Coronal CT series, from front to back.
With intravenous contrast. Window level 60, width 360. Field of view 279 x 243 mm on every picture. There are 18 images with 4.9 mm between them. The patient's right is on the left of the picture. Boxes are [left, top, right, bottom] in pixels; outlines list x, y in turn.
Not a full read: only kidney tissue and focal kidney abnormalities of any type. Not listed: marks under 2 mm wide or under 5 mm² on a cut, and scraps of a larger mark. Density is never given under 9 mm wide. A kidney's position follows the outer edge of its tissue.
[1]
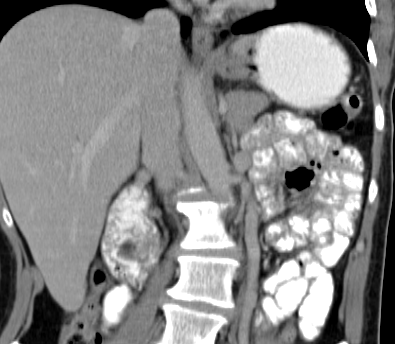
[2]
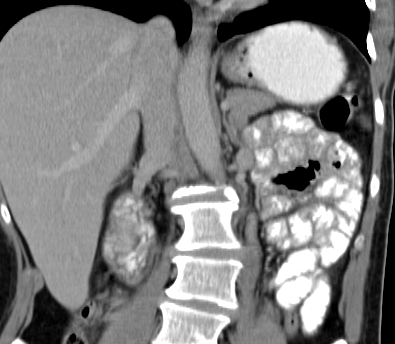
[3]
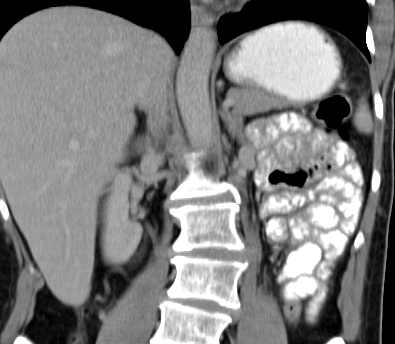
Right kidney: first seen on image 2. No focal lesion is marked on images 1 to 3.
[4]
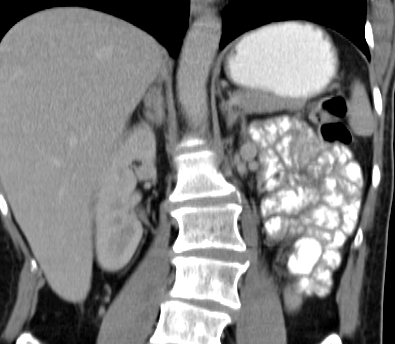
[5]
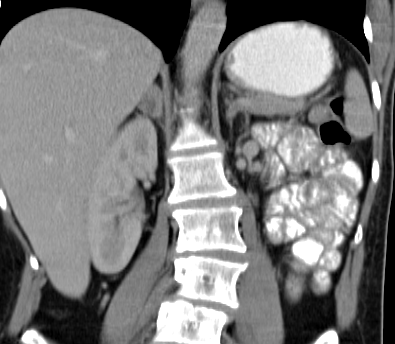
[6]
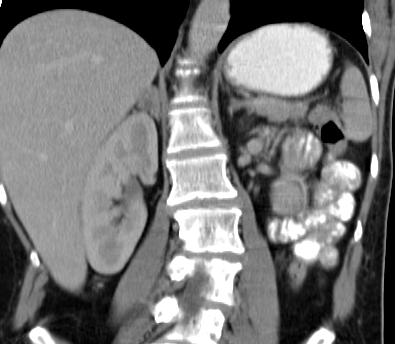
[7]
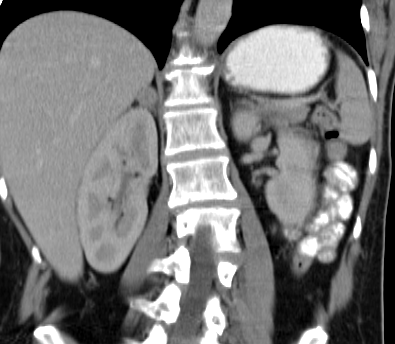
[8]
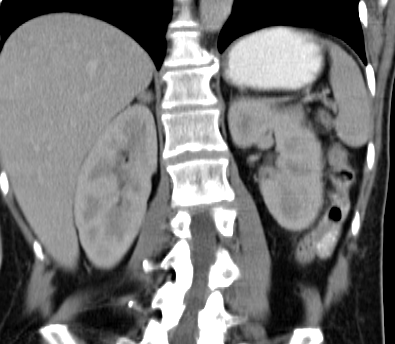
The left kidney comes into view on image 6. Image 4: right kidney [92, 123, 158, 274]. Images 4 to 8: no focal lesion recorded.
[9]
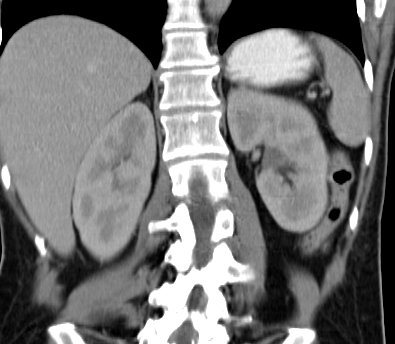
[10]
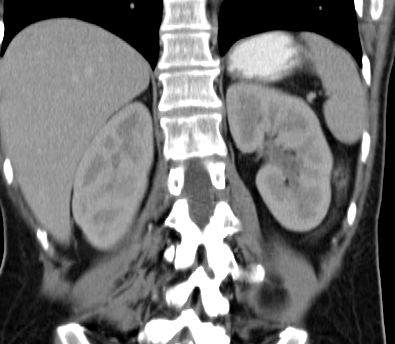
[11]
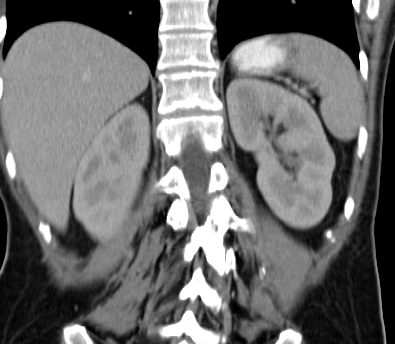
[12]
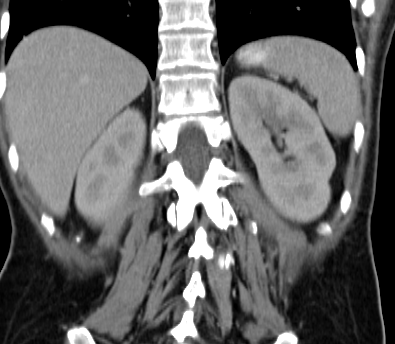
Image 12: right kidney [73, 108, 147, 227] and left kidney [227, 74, 338, 225]. Images 9 to 12: no focal lesion recorded.
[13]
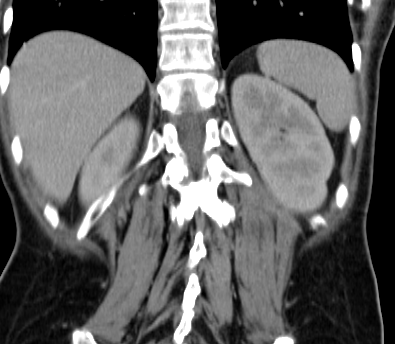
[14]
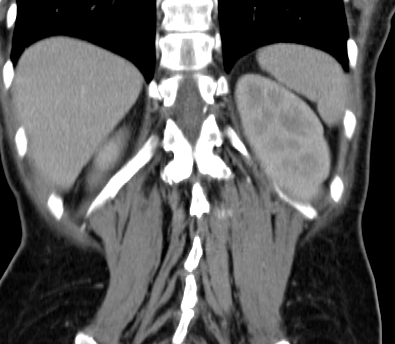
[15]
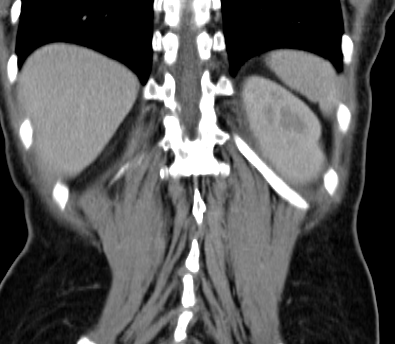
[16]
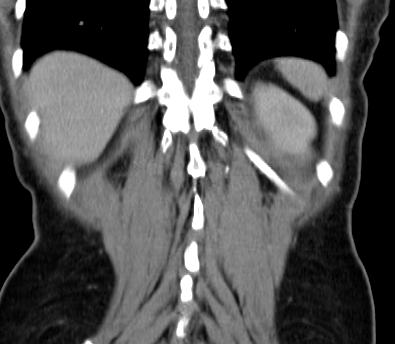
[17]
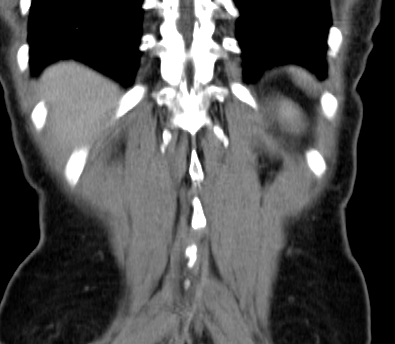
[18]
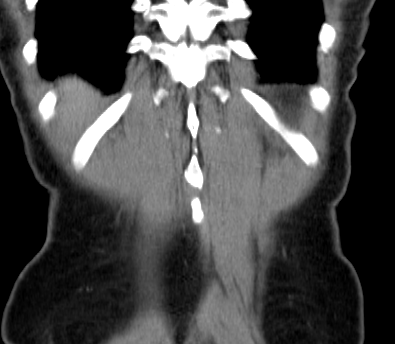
Images 13 to 18: no focal lesion recorded. Right kidney: last seen on image 14. Left kidney: last seen on image 17.
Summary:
Right kidney: about 12.5 cm long, about 180 mL of kidney tissue, no marked focal lesions.
Left kidney: about 12 cm long, about 190 mL of kidney tissue, no marked focal lesions.